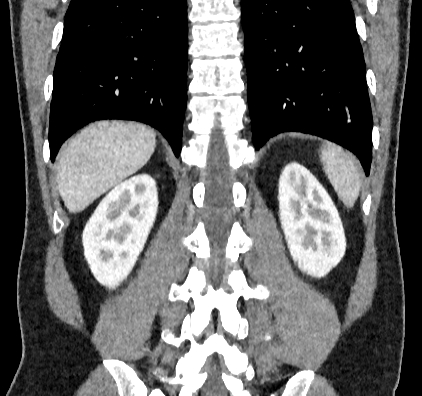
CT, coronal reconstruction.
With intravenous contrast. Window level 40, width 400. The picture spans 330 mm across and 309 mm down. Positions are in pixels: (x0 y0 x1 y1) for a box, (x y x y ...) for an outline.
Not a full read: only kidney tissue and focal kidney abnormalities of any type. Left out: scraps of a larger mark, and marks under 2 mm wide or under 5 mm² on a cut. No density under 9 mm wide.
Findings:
Right kidney tissue: (80 171 160 289). The left renal parenchyma is at (277 160 348 280).
No focal lesion is recorded in either kidney on this cut.